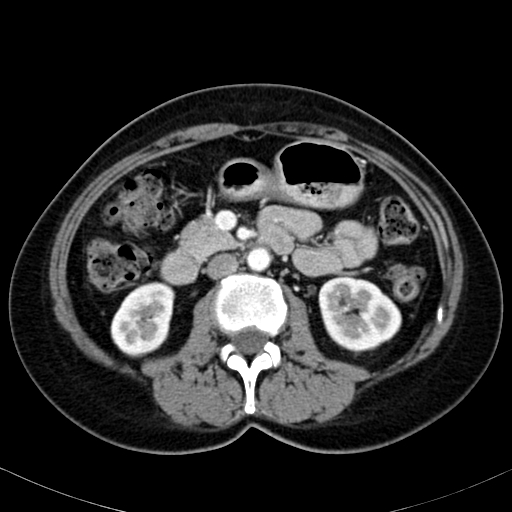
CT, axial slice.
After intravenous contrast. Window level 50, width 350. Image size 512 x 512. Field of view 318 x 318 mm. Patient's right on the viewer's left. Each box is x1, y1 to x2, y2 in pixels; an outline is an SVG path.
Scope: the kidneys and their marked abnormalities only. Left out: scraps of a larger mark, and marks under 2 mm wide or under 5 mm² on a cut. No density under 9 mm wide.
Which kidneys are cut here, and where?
Right kidney tissue: outline M149 283H160L166 285L174 292L172 313L167 335L164 341L155 349L141 354H130L122 350L116 343L111 333V324L116 312L125 298L131 292L142 285Z, at the level of its lower pole. Left kidney tissue: outline M338 277H353L368 281L378 287L384 295L390 298L399 309L401 316V325L392 338L372 349L367 350H353L339 344L334 340L324 322L323 313L320 308L319 292L328 281Z, at the level of its lower pole.
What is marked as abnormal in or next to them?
No focal abnormality is marked in the right kidney on this image.